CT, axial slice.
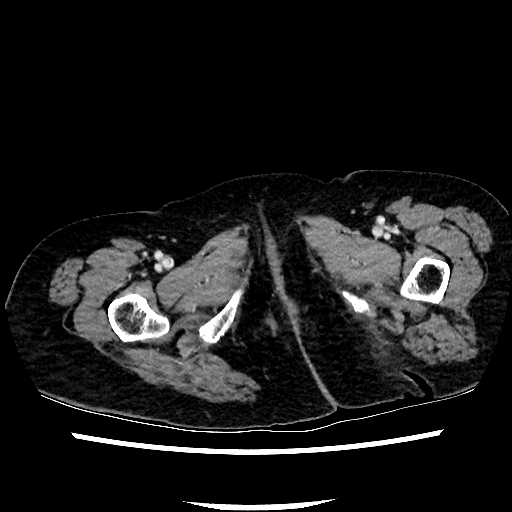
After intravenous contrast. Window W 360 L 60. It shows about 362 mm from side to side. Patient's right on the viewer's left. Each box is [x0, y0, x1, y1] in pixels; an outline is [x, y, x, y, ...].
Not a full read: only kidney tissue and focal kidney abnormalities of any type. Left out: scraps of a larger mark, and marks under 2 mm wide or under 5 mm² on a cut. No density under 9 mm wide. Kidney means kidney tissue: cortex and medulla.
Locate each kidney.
This slice is about 21 cm below the level of the kidneys and shows no kidney.
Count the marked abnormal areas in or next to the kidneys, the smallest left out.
None.